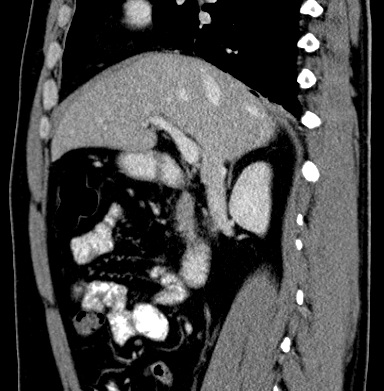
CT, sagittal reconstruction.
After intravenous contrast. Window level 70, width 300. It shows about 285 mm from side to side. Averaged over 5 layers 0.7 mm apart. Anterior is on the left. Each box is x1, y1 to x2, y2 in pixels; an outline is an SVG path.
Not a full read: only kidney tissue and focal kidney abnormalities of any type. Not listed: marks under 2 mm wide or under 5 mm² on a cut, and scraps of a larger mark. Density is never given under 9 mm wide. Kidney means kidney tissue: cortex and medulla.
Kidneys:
Right kidney x1=228 y1=160 x2=272 y2=235.
No focal abnormality is marked in the right kidney on this image.